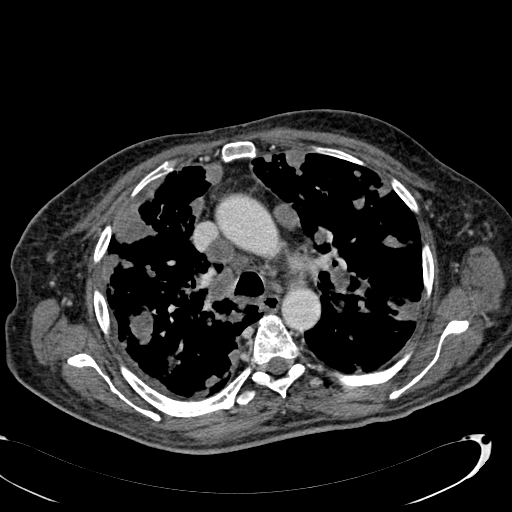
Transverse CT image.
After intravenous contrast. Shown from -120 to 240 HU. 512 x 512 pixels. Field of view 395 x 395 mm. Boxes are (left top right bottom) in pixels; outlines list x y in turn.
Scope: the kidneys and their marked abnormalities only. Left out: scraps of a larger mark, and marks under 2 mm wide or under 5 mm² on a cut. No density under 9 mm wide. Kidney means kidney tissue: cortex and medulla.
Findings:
This slice is roughly 17 cm above the level of the kidneys and shows no kidney.